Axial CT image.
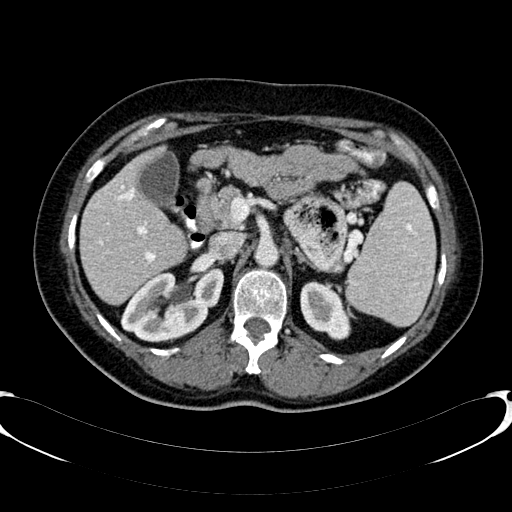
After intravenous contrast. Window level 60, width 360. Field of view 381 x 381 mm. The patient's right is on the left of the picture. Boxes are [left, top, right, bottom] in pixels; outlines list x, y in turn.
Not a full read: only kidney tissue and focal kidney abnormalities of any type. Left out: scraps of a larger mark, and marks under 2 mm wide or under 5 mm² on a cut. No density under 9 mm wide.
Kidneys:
Right kidney tissue: [119, 268, 226, 343], at the level of its interpolar region. Left kidney [298, 281, 351, 342]; the slice crosses its upper pole.
No abnormality is recorded in either kidney on this cut.